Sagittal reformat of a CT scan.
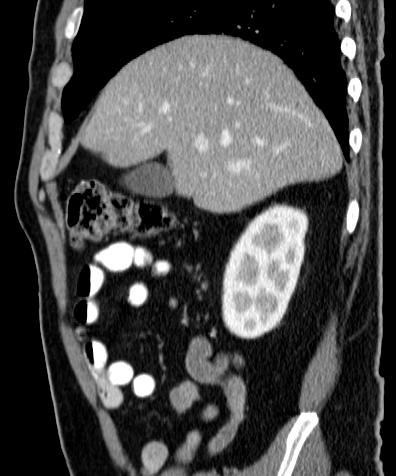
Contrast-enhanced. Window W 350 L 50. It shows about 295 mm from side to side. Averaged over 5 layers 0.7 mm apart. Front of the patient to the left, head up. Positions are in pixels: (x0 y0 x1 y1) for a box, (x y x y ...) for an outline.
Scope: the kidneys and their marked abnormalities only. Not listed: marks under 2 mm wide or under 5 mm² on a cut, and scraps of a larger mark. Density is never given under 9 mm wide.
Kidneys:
Right kidney tissue: outline (275 206 291 207 305 213 307 218 307 230 305 236 305 256 303 258 301 268 299 270 299 277 297 280 297 284 295 286 294 294 291 296 288 302 287 309 284 312 283 318 278 324 278 326 255 339 240 338 233 334 225 325 224 322 223 294 225 269 234 247 240 239 240 236 244 233 250 223 263 212).
No abnormality is recorded in the right kidney on this cut.